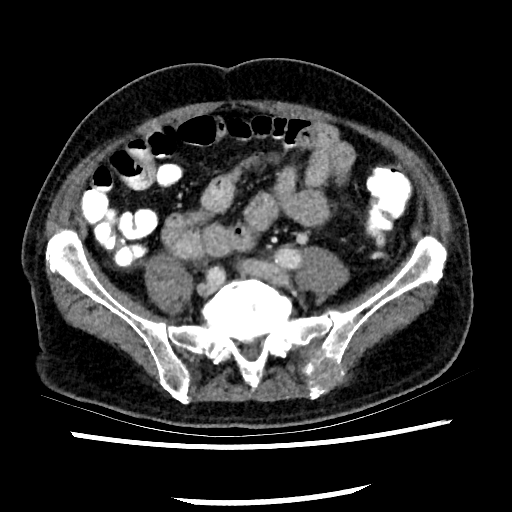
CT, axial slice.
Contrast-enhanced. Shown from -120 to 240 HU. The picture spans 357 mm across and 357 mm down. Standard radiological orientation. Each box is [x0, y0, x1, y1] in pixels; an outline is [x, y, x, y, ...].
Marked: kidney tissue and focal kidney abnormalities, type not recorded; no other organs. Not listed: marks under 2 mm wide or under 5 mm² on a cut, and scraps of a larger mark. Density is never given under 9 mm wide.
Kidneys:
No kidney is on this slice, which lies less than 3 cm below the level of the kidneys.